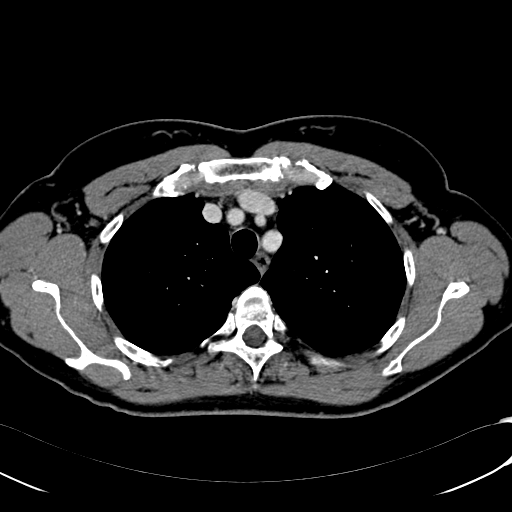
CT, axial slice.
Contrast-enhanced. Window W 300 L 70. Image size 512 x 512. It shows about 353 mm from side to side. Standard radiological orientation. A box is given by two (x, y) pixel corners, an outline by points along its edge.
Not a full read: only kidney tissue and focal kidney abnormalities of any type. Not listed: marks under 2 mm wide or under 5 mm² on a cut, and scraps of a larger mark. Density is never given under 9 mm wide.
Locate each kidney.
No kidney is on this slice, which lies about 21 cm above the level of the kidneys.
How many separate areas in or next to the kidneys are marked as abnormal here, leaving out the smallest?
None.